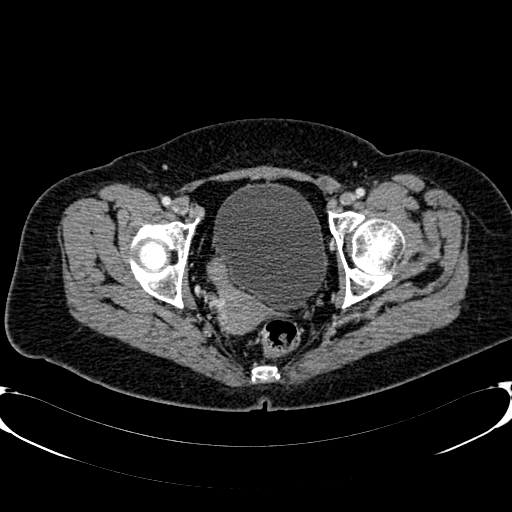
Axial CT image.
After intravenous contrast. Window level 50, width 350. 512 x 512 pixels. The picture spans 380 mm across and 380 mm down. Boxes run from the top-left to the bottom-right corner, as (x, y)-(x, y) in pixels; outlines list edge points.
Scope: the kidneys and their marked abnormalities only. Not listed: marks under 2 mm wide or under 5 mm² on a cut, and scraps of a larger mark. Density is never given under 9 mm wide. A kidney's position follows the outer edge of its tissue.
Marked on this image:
This slice is roughly 14 cm below the level of the kidney and shows no kidney.